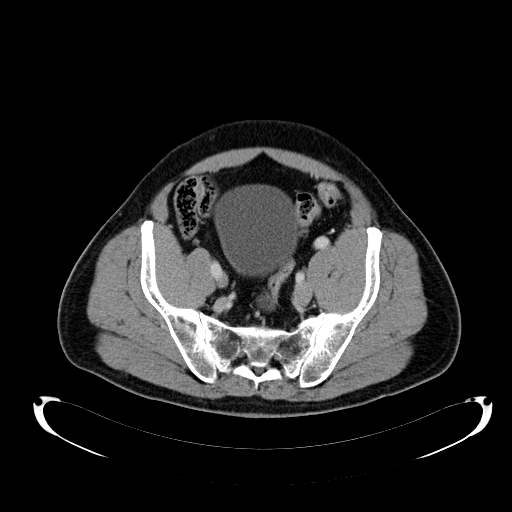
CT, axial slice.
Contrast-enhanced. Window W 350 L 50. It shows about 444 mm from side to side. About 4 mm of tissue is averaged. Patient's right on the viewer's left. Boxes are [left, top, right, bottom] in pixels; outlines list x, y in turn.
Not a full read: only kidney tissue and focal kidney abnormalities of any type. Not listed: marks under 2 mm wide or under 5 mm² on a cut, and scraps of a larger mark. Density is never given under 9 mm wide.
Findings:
No kidney is on this slice, which lies roughly 9 cm below the level of the kidneys.